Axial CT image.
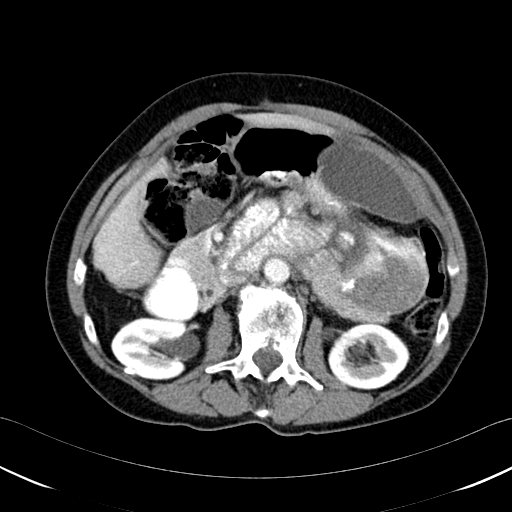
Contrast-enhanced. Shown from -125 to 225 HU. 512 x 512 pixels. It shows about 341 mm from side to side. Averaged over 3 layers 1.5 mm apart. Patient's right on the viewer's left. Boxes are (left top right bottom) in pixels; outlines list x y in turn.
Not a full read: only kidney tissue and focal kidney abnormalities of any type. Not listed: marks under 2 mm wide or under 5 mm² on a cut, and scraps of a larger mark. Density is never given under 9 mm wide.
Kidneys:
Right kidney (109 317 187 381); the slice crosses its mid portion. Left kidney tissue: (326 322 410 391).
No focal abnormality is marked in either kidney on this image.